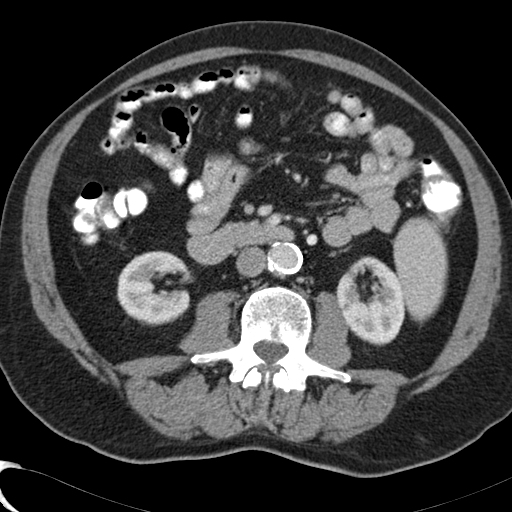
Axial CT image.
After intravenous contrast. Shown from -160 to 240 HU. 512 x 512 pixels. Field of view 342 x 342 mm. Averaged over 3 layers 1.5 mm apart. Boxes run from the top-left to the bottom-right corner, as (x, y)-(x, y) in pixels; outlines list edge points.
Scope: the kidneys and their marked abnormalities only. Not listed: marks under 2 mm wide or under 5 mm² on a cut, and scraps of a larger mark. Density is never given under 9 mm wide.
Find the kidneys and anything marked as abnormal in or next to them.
Right kidney tissue: (116, 249)-(192, 325). The left renal parenchyma is at (334, 255)-(406, 346).
Left renal lesion, at (342, 305)-(348, 311); under 5 mm on this cut.
No focal abnormality is marked in the right kidney on this image.